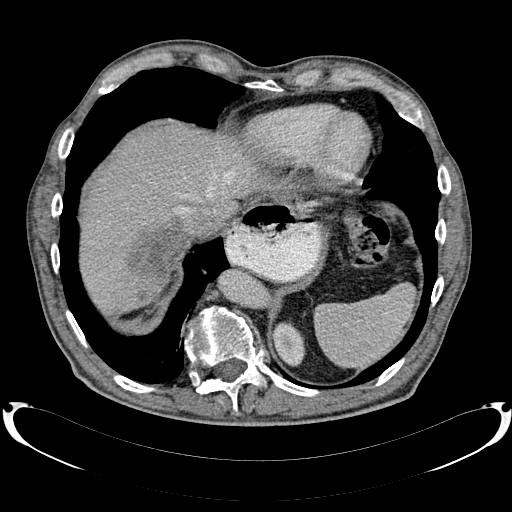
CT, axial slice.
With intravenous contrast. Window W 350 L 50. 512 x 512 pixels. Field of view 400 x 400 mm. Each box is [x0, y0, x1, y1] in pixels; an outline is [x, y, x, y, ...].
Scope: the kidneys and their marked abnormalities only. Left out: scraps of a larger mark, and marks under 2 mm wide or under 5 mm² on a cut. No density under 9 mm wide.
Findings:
The right kidney is not seen on this cut. Left kidney tissue: [273, 323, 305, 368], at the level of its upper pole.
No focal abnormality is marked in the left kidney on this image.